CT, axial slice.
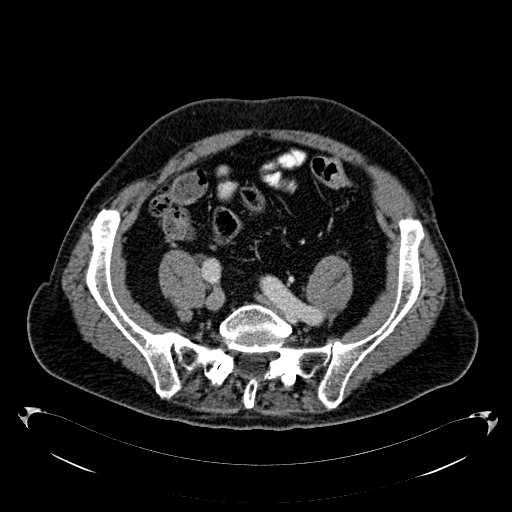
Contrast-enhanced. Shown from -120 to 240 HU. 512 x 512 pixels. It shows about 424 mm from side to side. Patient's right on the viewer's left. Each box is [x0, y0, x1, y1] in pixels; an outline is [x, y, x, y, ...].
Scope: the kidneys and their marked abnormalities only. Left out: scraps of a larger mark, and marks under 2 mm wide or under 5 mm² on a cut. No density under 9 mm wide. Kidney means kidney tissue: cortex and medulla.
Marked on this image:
No kidney is on this slice, which lies roughly 7 cm below the level of the kidney.